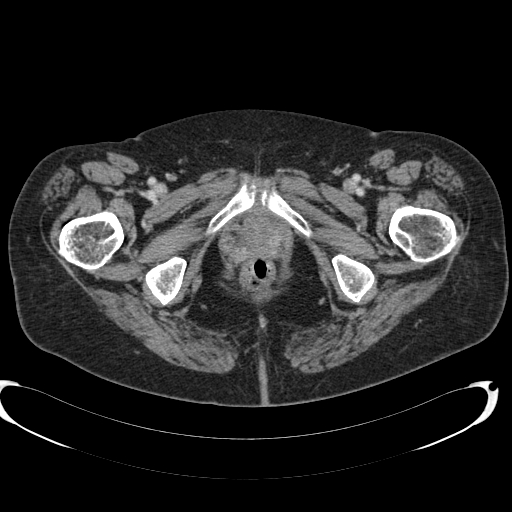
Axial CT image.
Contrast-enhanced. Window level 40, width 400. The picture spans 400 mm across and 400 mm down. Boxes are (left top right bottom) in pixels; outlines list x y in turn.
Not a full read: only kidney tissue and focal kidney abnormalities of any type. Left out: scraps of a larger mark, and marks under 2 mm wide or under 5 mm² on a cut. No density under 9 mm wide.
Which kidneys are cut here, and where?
This slice is roughly 17 cm below the level of the kidneys and shows no kidney.
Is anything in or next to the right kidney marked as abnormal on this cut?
No.
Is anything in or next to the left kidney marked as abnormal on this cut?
No.